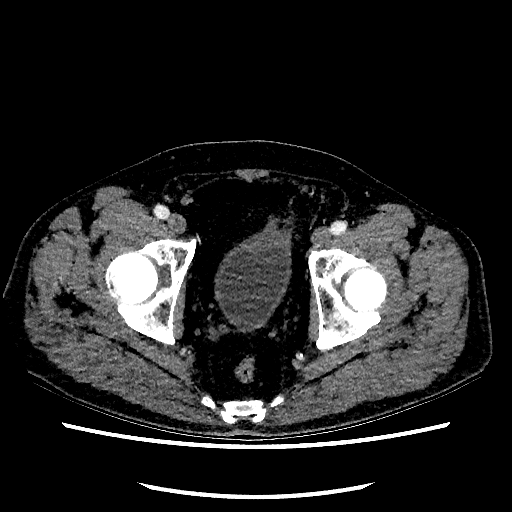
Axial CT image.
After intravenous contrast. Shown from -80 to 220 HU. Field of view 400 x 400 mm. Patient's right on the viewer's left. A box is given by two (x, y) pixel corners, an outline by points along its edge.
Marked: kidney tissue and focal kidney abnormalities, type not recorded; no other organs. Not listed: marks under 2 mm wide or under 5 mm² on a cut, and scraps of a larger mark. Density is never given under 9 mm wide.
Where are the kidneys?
No kidney is on this slice, which lies roughly 16 cm below the level of the kidneys.
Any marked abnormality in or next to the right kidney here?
No.
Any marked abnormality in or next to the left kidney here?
No.